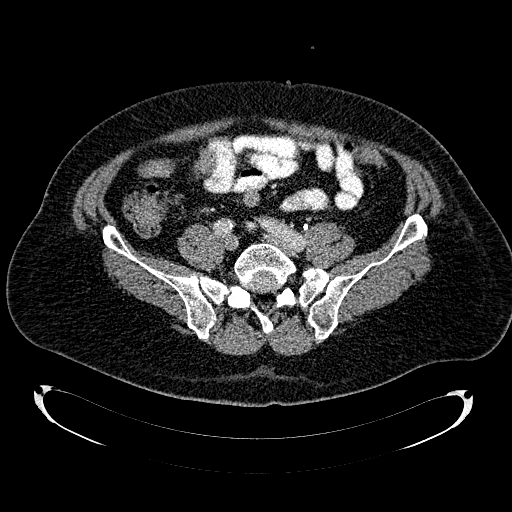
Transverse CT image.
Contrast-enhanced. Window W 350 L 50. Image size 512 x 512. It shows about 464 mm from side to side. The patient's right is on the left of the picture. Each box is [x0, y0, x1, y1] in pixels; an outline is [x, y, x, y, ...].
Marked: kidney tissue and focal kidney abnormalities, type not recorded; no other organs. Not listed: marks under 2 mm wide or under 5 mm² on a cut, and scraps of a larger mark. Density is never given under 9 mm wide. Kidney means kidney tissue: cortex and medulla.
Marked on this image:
No kidney is on this slice, which lies roughly 7 cm below the level of the kidneys.